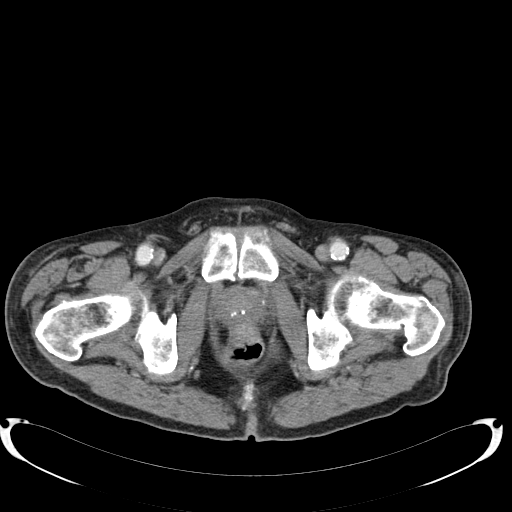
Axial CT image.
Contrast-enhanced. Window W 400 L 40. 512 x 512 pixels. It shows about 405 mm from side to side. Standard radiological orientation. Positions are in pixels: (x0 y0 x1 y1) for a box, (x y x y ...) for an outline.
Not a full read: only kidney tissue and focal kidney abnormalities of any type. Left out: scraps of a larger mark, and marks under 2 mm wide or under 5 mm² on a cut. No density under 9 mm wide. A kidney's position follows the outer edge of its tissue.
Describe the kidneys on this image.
The slice lies below the level of the kidney, by about 18 cm; no kidney tissue is cut.